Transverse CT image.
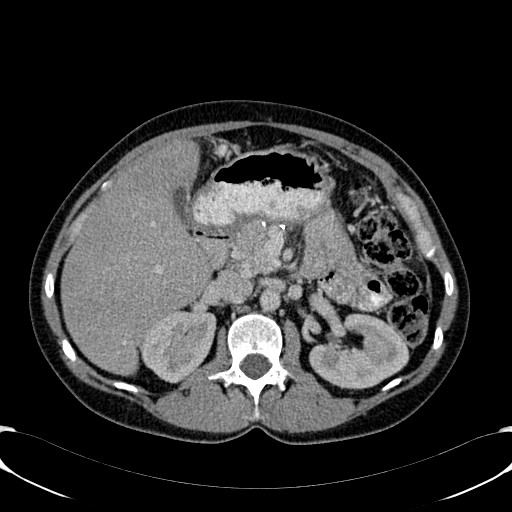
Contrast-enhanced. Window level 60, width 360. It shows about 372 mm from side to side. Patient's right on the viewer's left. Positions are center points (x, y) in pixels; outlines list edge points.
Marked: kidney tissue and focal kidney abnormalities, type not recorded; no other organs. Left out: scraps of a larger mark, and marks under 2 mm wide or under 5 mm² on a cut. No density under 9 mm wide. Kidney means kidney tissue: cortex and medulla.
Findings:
Right kidney tissue: outline (175, 311) (212, 313) (216, 316) (216, 332) (210, 352) (203, 360) (199, 368) (183, 381) (166, 383) (161, 380) (153, 370) (145, 366) (141, 352) (141, 346) (145, 337) (151, 330) (168, 315), at the level of its upper pole. Left kidney tissue: outline (355, 313) (376, 317) (377, 319) (384, 321) (394, 327) (401, 333) (409, 352) (409, 359) (407, 364) (399, 372) (387, 377) (372, 387) (363, 389) (349, 389) (340, 387) (330, 381) (323, 379) (315, 371) (309, 359) (310, 351) (316, 345) (319, 344) (333, 345) (338, 351) (359, 352) (364, 346) (364, 336) (349, 331) (343, 324) (349, 315), at the level of its mid portion.
No abnormality is recorded in either kidney on this cut.